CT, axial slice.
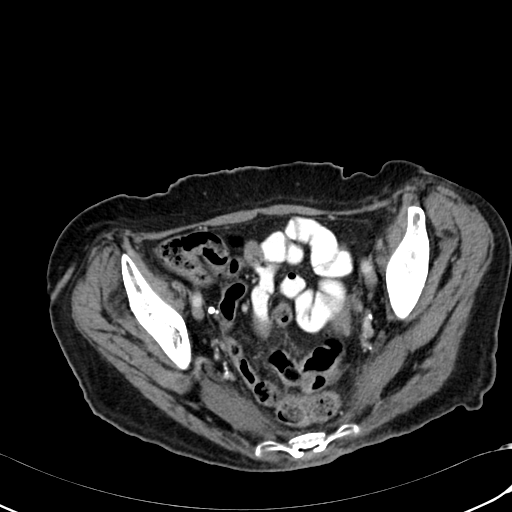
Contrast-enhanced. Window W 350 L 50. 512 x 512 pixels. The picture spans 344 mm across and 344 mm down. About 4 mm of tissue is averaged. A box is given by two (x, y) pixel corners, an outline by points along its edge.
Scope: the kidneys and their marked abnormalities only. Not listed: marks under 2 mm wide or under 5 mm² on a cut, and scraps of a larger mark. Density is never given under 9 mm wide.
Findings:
This slice is roughly 12 cm below the level of the kidneys and shows no kidney.